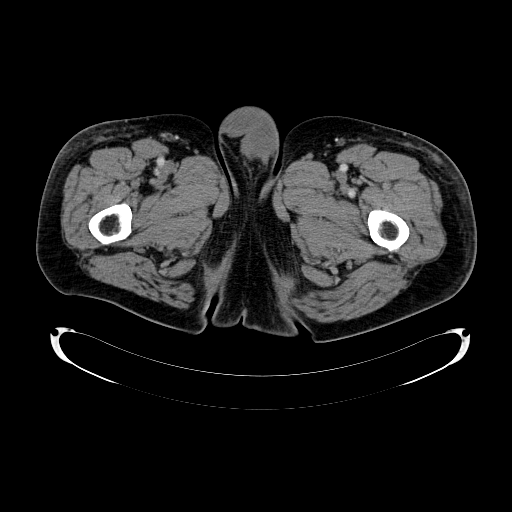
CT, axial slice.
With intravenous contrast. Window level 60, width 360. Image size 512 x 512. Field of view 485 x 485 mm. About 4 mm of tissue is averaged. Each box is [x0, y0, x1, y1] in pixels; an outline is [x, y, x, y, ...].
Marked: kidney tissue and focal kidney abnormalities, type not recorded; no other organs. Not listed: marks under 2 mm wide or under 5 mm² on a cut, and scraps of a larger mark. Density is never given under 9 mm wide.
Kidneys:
The slice lies below the level of the kidneys, by about 24 cm; no kidney tissue is cut.